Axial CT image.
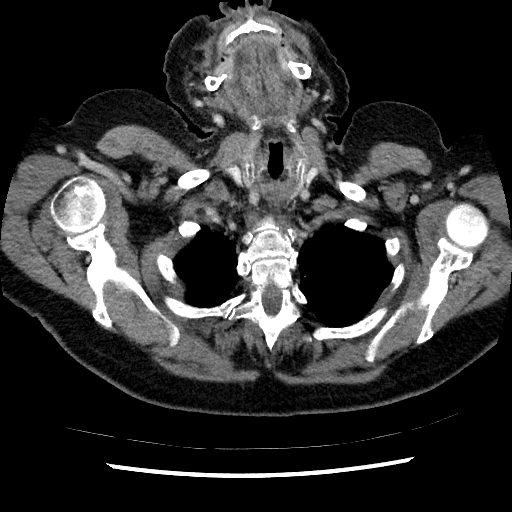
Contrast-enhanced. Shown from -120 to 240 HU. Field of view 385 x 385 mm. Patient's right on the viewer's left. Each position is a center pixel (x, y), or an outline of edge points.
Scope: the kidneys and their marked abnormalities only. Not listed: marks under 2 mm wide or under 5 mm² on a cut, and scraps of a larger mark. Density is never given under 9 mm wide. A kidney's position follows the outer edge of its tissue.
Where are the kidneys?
No kidney is on this slice, which lies about 19 cm above the level of the kidneys.
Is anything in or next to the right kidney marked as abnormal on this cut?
No.
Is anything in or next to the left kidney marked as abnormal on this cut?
No.